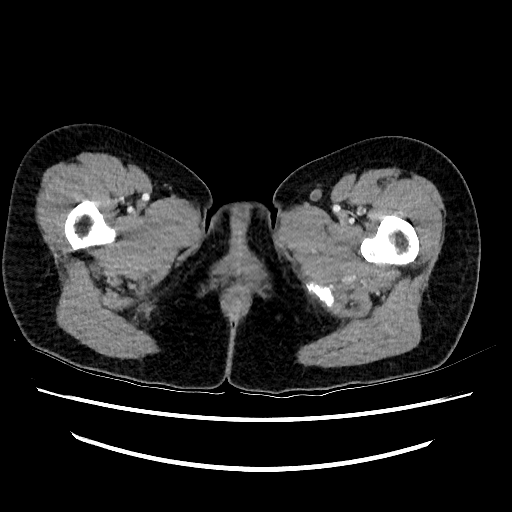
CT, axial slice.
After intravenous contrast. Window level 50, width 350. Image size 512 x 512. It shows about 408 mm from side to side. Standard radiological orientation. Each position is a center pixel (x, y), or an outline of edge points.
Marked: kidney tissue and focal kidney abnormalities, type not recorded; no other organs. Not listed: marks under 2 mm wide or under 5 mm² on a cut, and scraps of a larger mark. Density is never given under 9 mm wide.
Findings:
No kidney is on this slice, which lies about 26 cm below the level of the kidneys.